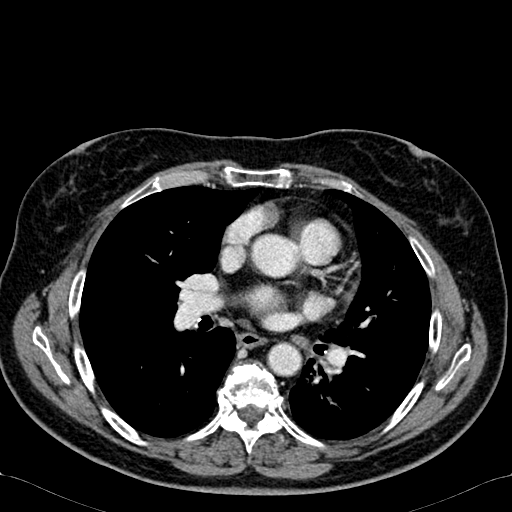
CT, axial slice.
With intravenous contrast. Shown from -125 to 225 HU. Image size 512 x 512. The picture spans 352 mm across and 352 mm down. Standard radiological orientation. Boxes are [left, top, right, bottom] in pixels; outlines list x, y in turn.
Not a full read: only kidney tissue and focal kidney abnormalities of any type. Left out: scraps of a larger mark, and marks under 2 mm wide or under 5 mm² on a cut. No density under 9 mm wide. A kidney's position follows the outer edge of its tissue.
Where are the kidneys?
The slice lies above the level of the kidney, by roughly 13 cm; no kidney tissue is cut.
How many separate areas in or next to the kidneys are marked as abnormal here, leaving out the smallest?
None.